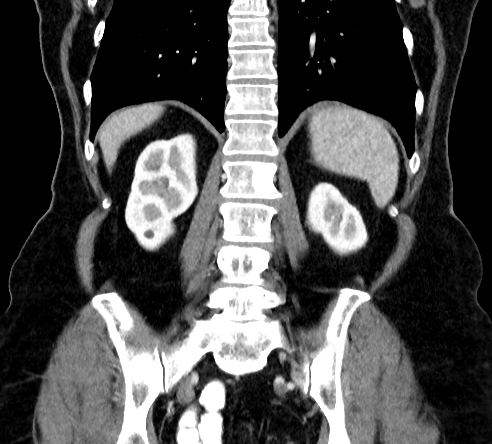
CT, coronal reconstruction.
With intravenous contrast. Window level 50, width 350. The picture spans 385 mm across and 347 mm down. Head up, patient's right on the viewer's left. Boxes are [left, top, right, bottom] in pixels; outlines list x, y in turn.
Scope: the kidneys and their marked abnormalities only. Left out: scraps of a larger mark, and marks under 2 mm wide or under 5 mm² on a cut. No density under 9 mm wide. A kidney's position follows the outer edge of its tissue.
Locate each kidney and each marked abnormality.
Right kidney tissue: outline [183, 134, 189, 134, 195, 139, 195, 182, 197, 192, 192, 204, 187, 210, 176, 217, 172, 222, 172, 230, 166, 240, 158, 247, 154, 249, 148, 249, 138, 241, 133, 232, 128, 227, 125, 218, 125, 210, 131, 192, 131, 183, 135, 177, 136, 164, 146, 148, 156, 140, 170, 140, 176, 136]. Left kidney tissue: outline [322, 182, 333, 185, 358, 210, 362, 218, 365, 230, 367, 232, 367, 242, 359, 249, 351, 252, 334, 250, 331, 248, 329, 243, 312, 228, 312, 225, 309, 221, 309, 204, 314, 188, 316, 185].
- The right kidney has an abnormality of 8 x 7 mm, lower pole, at [143, 229, 155, 239].
- Right renal abnormality, at [153, 165, 159, 170]; only its edge is cut here.
No abnormality is recorded in the left kidney on this cut.